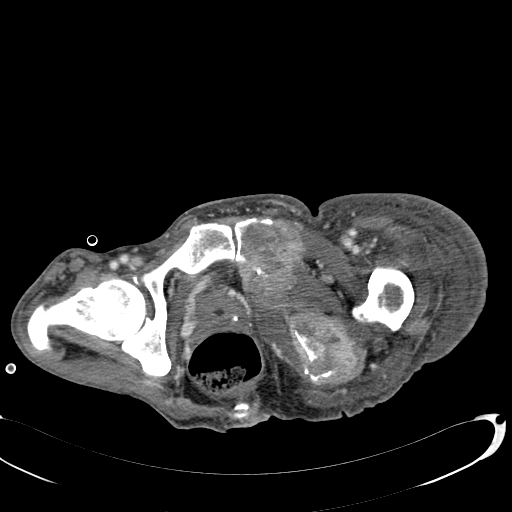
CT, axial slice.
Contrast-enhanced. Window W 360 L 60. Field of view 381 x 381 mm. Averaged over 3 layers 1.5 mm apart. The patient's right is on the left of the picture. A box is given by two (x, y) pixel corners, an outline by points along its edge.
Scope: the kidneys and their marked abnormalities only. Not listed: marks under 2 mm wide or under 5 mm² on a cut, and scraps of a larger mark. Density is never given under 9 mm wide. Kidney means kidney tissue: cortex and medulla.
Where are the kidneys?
The slice lies below the level of the kidney, by about 14 cm; no kidney tissue is cut.
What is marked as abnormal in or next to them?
None.